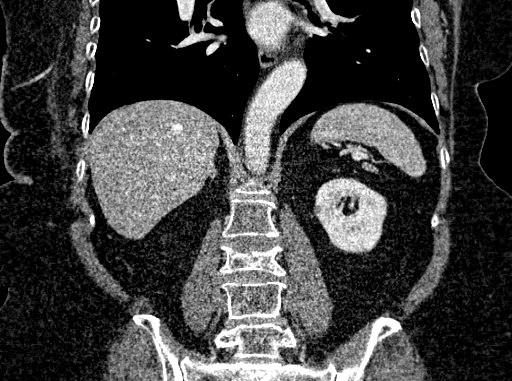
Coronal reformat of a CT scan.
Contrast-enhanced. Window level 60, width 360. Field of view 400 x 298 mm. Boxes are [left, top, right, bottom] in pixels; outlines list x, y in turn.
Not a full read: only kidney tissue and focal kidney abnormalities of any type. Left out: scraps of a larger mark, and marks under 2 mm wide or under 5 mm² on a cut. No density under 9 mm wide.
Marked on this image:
The right kidney is not seen on this cut. Left kidney [313, 177, 389, 256].
The left kidney has a focal lesion of 6 x 5 mm, medial part, at [314, 204, 322, 214].